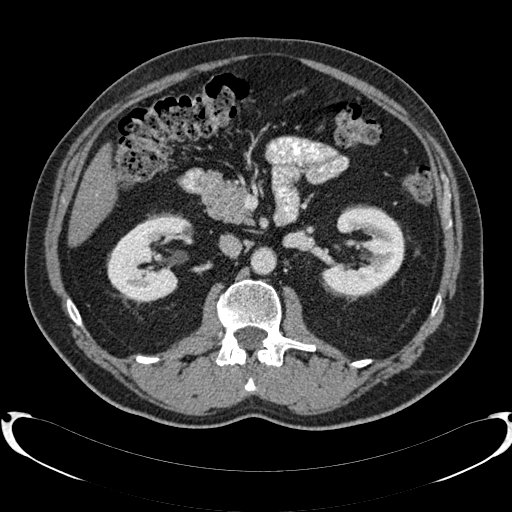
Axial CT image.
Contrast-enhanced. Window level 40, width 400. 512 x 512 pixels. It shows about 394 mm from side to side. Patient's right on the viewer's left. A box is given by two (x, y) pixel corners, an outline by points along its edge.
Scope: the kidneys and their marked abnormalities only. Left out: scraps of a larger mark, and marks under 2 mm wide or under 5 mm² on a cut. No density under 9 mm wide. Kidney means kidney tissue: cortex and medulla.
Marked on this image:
Right kidney (106, 214)-(192, 304); the slice crosses its mid portion. Left kidney tissue: (322, 207)-(407, 298); the slice crosses its mid portion.
9 by 8 mm focal abnormality of the right kidney, anteromedial part, at (181, 225)-(195, 237).
No focal abnormality is marked in the left kidney on this image.